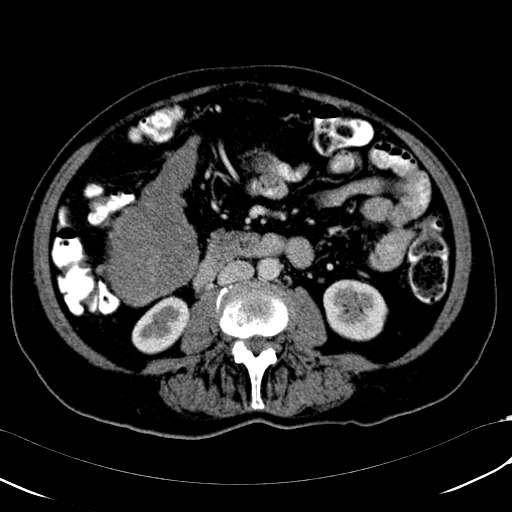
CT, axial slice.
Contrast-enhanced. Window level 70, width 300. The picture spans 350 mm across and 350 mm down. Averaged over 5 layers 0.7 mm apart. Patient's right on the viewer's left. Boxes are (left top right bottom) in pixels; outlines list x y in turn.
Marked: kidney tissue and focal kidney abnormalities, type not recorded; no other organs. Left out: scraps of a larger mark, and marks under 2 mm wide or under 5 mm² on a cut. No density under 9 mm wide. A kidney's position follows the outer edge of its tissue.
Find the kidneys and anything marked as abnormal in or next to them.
Right kidney (129 295 190 357), at the level of its lower pole. The left renal parenchyma is at (321 278 389 342); the slice crosses its lower pole.
No focal lesion is recorded in either kidney on this cut.